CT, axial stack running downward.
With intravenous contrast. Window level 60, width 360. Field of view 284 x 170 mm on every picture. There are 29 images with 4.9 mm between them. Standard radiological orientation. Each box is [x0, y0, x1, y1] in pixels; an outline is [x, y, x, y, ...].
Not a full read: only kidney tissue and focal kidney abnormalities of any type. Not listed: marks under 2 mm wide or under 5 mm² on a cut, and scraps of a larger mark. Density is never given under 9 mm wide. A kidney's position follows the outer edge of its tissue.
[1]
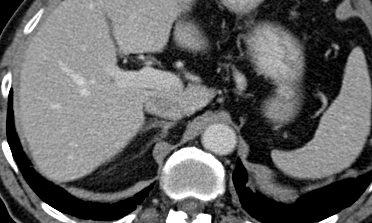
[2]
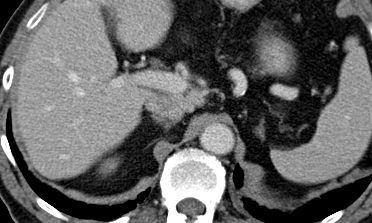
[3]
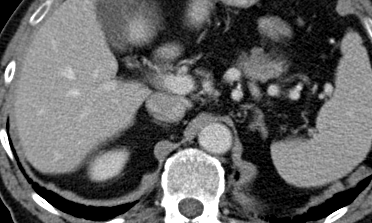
The right kidney comes into view on image 2. On image 2, right kidney [98, 156, 121, 174]. No abnormality is marked on images 1 to 3.
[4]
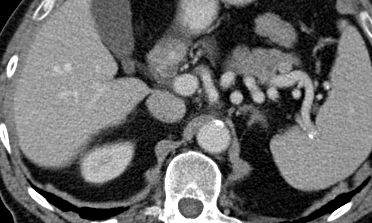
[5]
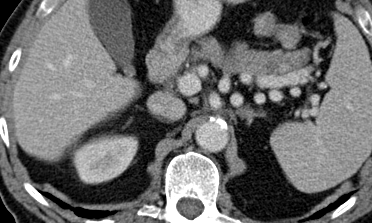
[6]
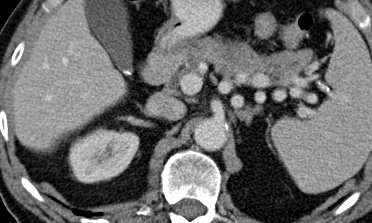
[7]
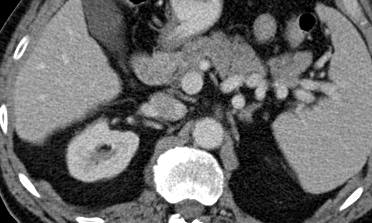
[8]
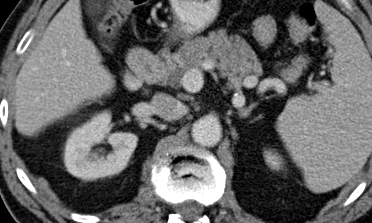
Left kidney: first seen on image 8. Image 7: right kidney [65, 118, 141, 183]. Images 4 to 8: no abnormality recorded.
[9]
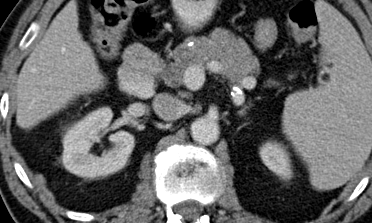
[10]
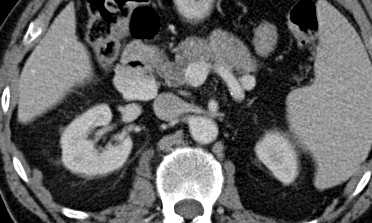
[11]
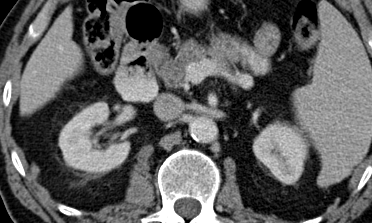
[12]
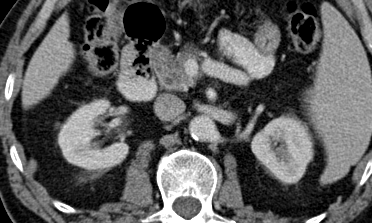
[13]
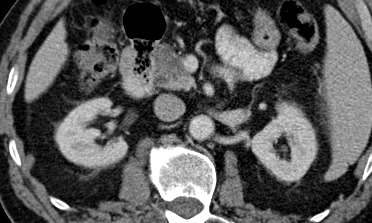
On image 11, right kidney [57, 99, 132, 175] and left kidney [251, 120, 310, 186]. No abnormality is marked on images 9 to 13.
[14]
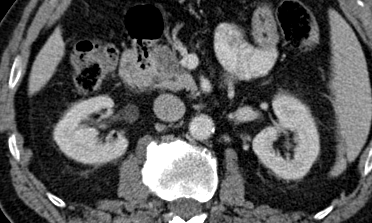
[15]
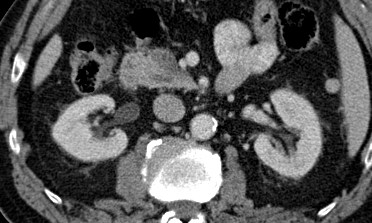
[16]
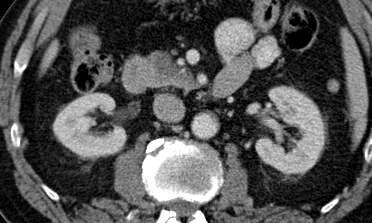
On image 16, right kidney [51, 90, 127, 161] and left kidney [253, 85, 327, 177]. No abnormality is marked on images 14 to 16.
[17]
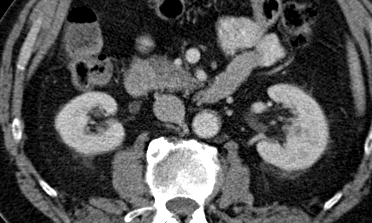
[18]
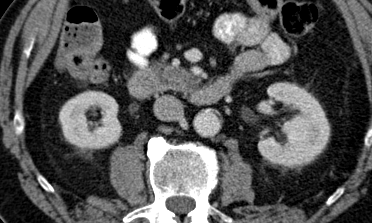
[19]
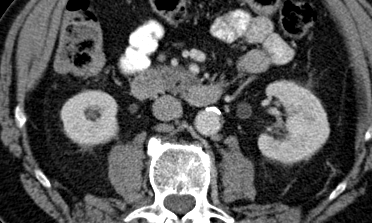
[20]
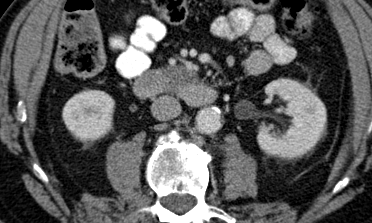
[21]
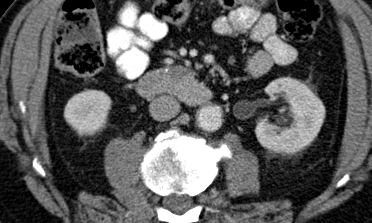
Image 17: right kidney [54, 90, 126, 157] and left kidney [255, 82, 329, 173]. The left kidney shows an abnormality that goes on past image 21.
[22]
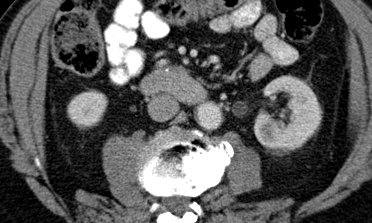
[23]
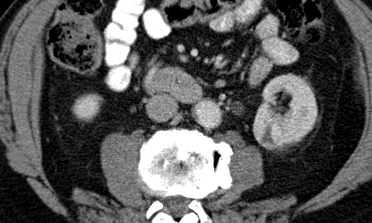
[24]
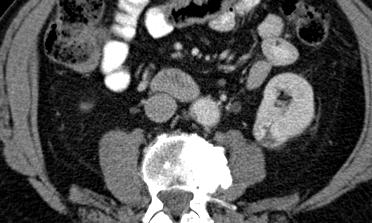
On image 24, left kidney outline [285, 73, 300, 75, 302, 78, 304, 78, 312, 87, 314, 100, 314, 115, 312, 121, 300, 134, 294, 135, 291, 138, 288, 138, 288, 132, 285, 123, 281, 119, 274, 119, 271, 117, 258, 119, 258, 111, 261, 102, 265, 98, 265, 90, 268, 82, 276, 75]. An abnormality on the left continues beyond image 24. Right kidney: last seen on image 23.
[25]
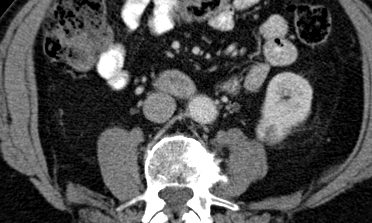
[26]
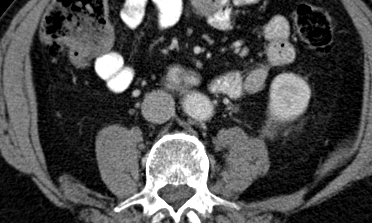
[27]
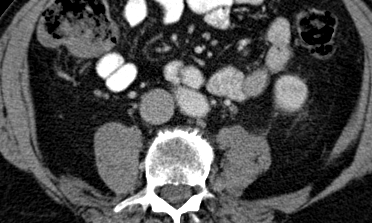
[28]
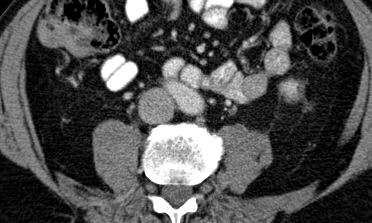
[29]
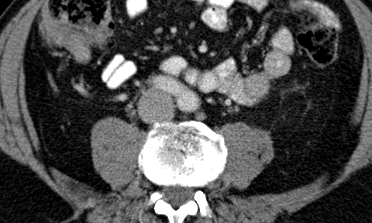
Image 27: left kidney [273, 73, 310, 114]. Abnormality of the left kidney, posteromedial part, at the junction of the lower pole and interpolar region, 30 x 26 mm, seen from image 21 to 26; on image 23 it is at [252, 113, 289, 151]; about 100 HU inside. 6 x 4 mm abnormality of the left kidney, lower pole, on image 28 at [297, 85, 305, 94]. The left kidney ends on image 28.
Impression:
Right kidney: about 12 cm long, about 140 mL of kidney tissue, no marked abnormalities.
Left kidney: about 12 cm long, about 140 mL of kidney tissue, two marked abnormalities.